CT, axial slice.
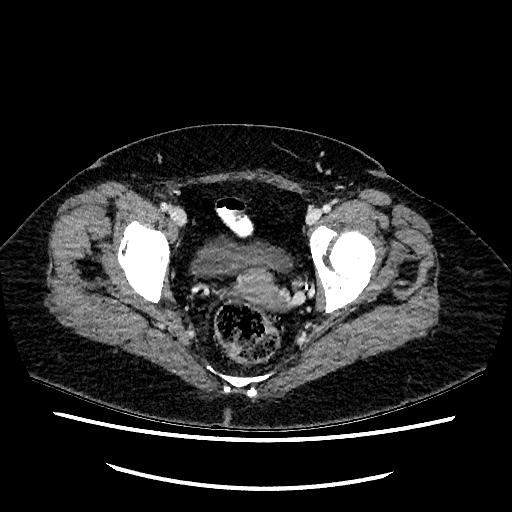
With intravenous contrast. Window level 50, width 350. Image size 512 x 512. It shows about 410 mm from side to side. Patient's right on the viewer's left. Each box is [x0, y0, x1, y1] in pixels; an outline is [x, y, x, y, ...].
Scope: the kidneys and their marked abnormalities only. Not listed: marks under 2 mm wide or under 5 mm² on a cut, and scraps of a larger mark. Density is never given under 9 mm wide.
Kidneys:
This slice is about 11 cm below the level of the kidneys and shows no kidney.